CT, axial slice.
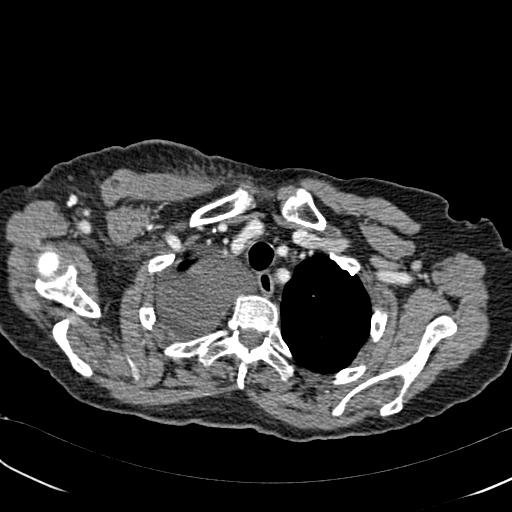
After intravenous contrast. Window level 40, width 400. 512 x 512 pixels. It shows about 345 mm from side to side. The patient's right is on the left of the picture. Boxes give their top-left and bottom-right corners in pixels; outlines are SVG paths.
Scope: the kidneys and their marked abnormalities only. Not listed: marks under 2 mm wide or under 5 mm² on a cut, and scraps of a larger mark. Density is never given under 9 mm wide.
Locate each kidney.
This slice is about 23 cm above the level of the kidney and shows no kidney.
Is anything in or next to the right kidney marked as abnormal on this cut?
No.
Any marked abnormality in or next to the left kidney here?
No.